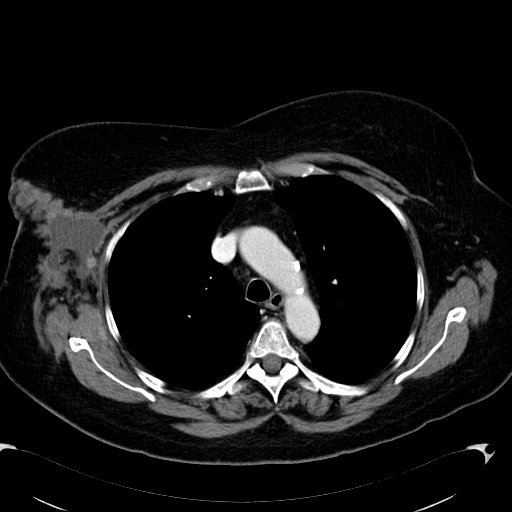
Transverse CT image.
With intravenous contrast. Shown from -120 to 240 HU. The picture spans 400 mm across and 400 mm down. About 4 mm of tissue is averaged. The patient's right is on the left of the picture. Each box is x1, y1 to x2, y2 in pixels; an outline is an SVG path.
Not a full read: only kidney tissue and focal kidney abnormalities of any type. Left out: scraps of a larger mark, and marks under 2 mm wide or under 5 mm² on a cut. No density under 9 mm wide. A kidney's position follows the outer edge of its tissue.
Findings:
This slice is roughly 17 cm above the level of the kidneys and shows no kidney.